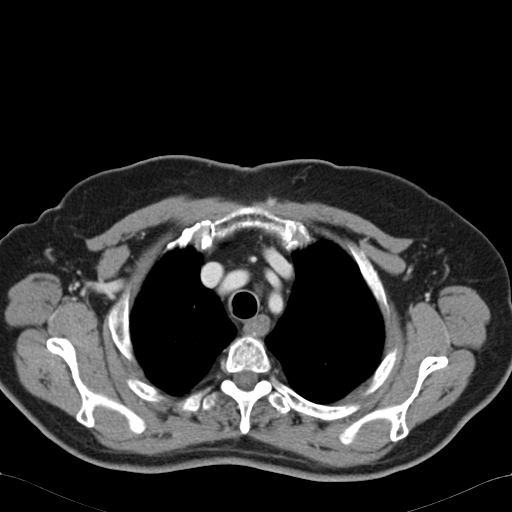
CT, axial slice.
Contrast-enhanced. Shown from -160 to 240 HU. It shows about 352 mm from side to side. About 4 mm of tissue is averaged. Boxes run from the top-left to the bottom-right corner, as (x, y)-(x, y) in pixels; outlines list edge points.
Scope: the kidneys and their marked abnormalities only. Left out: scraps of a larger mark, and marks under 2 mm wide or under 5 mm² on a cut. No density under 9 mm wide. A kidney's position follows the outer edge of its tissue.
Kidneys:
The slice lies above the level of the kidney, by roughly 22 cm; no kidney tissue is cut.